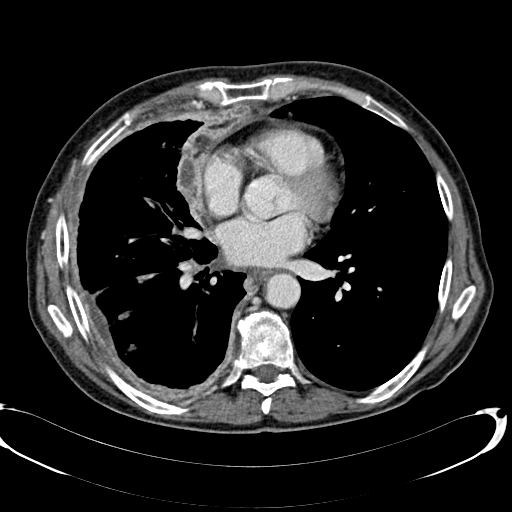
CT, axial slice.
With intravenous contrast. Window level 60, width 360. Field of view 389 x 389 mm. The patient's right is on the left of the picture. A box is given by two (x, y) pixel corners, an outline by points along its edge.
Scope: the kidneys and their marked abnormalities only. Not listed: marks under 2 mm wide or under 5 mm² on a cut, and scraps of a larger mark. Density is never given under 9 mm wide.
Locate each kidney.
The slice lies above the level of the kidney, by about 11 cm; no kidney tissue is cut.
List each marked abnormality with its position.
None.